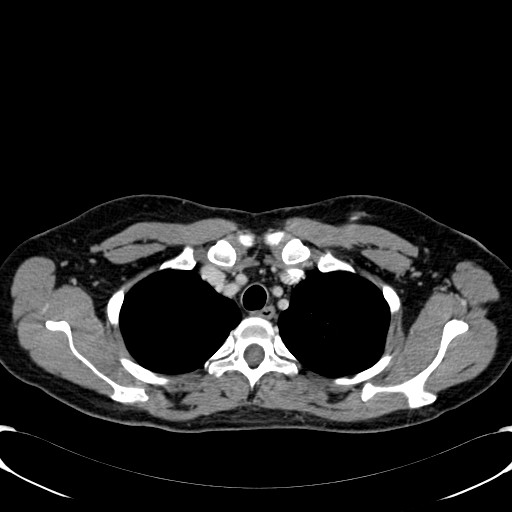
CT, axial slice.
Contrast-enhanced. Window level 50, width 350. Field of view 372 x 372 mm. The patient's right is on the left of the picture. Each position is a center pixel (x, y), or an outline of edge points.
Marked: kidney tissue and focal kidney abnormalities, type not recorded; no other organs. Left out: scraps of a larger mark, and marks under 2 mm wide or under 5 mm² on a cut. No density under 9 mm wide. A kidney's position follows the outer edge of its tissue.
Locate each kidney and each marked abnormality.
No kidney is on this slice, which lies about 19 cm above the level of the kidneys.